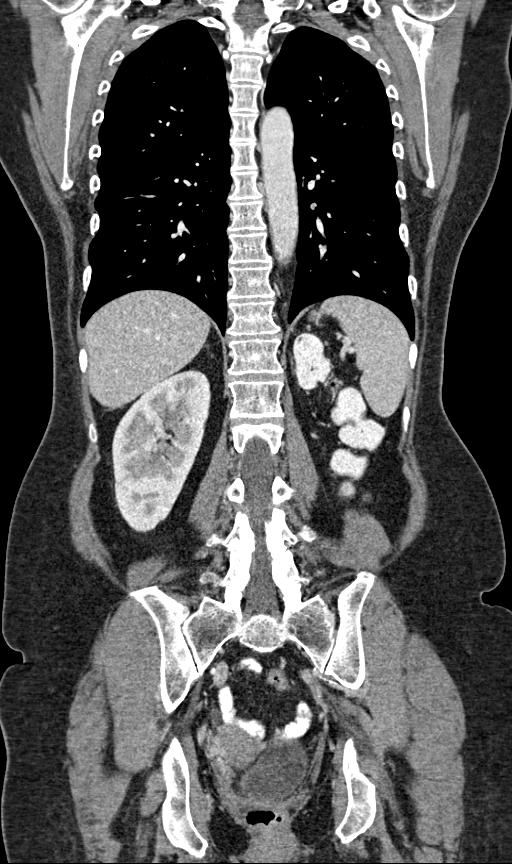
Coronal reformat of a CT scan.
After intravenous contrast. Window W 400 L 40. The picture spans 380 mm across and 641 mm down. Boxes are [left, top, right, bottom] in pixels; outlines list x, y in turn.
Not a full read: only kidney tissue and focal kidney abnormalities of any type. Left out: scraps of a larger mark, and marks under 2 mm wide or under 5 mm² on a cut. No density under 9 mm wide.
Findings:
The right renal parenchyma is at [110, 369, 214, 535]. The left kidney is not seen on this cut.
No focal abnormality is marked in the right kidney on this image.